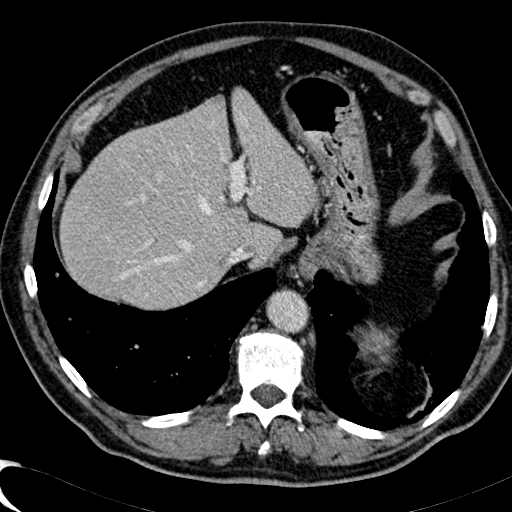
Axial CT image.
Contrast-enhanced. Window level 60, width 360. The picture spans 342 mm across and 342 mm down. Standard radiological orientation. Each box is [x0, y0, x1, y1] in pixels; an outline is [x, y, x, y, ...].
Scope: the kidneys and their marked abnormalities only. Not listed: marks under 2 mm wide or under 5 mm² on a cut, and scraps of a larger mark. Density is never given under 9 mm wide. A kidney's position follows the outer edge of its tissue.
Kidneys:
This slice is about 4 cm above the level of the kidneys and shows no kidney.